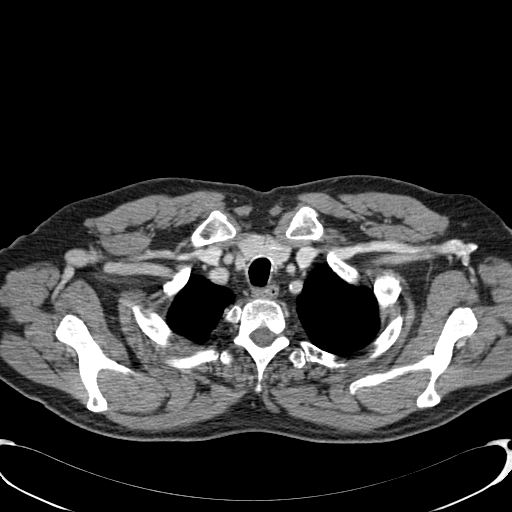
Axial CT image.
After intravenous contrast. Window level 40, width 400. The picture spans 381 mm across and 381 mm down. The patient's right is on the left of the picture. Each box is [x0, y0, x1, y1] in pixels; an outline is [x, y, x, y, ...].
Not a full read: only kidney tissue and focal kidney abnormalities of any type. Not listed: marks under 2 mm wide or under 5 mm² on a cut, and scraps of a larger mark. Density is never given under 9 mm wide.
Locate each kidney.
No kidney is on this slice, which lies roughly 27 cm above the level of the kidneys.
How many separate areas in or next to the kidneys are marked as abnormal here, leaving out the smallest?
None.